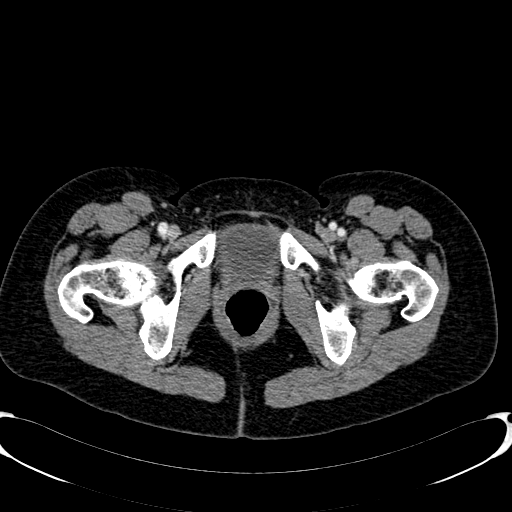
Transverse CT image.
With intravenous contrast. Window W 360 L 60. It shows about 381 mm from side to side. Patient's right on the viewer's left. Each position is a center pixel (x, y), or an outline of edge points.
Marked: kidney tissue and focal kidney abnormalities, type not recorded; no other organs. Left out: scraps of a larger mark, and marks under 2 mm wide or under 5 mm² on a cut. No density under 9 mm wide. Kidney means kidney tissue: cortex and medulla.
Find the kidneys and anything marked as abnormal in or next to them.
This slice is roughly 20 cm below the level of the kidneys and shows no kidney.